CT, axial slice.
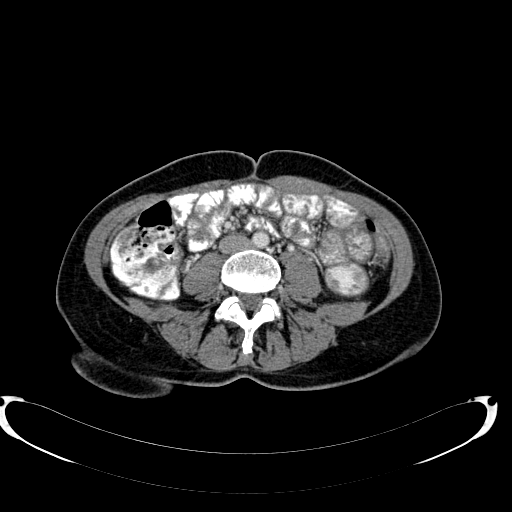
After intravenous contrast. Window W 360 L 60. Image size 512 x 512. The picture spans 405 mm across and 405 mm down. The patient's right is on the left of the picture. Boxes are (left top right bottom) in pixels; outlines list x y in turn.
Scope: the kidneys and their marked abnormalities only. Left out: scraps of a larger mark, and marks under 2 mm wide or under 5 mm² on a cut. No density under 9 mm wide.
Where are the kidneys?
The slice lies below the level of the kidney, by less than 3 cm; no kidney tissue is cut.
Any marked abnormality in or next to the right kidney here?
No.
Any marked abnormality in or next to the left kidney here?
No.